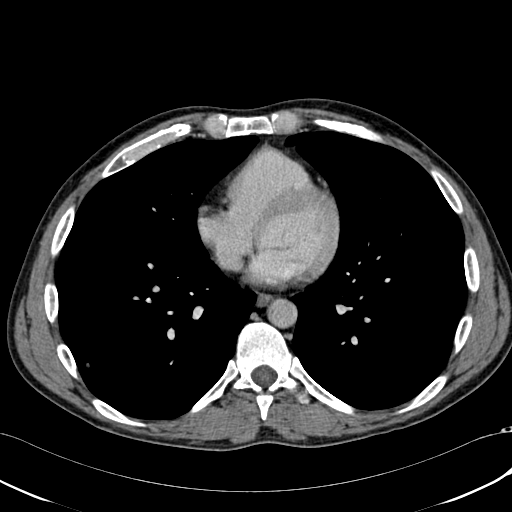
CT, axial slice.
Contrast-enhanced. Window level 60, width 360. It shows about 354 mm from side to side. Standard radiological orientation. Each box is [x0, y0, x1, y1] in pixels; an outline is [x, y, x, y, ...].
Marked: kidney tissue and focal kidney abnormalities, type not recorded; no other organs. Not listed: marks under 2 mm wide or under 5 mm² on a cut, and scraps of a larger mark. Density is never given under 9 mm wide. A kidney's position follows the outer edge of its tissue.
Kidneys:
No kidney is on this slice, which lies about 11 cm above the level of the kidneys.